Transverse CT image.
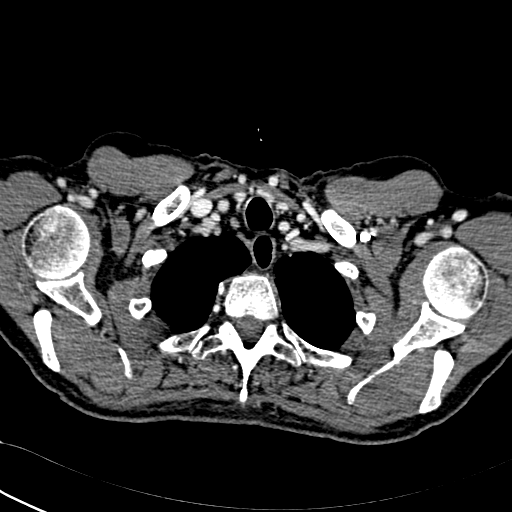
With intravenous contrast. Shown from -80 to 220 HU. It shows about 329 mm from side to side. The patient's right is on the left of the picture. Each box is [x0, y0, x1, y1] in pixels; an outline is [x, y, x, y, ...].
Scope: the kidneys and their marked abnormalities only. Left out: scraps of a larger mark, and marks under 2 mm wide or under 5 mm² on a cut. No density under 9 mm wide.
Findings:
No kidney is on this slice, which lies roughly 26 cm above the level of the kidney.